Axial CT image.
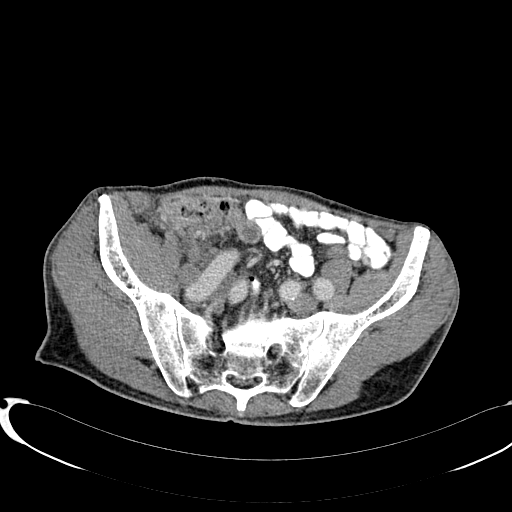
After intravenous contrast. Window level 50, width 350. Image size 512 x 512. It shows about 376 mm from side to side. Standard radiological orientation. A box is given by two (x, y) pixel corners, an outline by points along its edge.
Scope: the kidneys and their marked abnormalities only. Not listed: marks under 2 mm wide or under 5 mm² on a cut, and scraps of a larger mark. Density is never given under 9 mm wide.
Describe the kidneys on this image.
The slice lies below the level of the kidneys, by about 11 cm; no kidney tissue is cut.